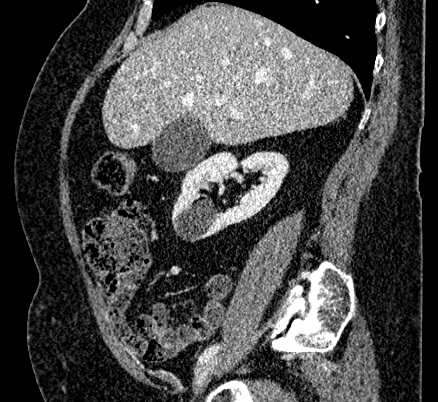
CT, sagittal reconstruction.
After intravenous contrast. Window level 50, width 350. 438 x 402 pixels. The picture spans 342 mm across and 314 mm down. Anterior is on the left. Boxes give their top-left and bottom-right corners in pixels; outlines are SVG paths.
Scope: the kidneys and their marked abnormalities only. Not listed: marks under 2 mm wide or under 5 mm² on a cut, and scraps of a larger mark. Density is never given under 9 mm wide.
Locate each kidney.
Right kidney tissue: in two parts, outline M220 152L233 154L234 158L237 161V166L223 175V178L221 180L212 181L206 187L202 188L199 191V196L201 200L188 207L181 213L177 219V223L174 224L172 217L173 209L177 198L182 191V185L188 174L203 161Z and outline M268 150H274L280 155H282L288 163L285 177L278 192L262 210L254 216L247 218L237 224L230 225L204 238L211 226L217 210H224L239 204L242 199L253 188L257 187L263 180V175L259 169H253L243 166L242 163L245 159L254 155L257 152H263Z.
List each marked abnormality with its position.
37 x 26 mm abnormality of the right kidney, anterior part, at x1=175 y1=198 x2=217 y2=240; attenuation near 10 HU, darker than the nearby kidney tissue (about 145 HU).